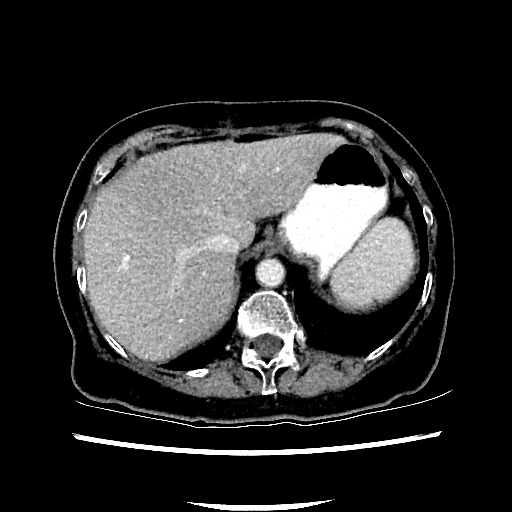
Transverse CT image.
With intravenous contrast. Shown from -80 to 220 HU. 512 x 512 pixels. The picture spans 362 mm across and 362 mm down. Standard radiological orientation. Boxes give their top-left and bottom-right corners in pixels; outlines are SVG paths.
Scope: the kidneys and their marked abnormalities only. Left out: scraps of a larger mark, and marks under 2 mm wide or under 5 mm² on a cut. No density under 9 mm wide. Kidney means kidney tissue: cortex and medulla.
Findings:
The slice lies above the level of the kidneys, by about 3 cm; no kidney tissue is cut.